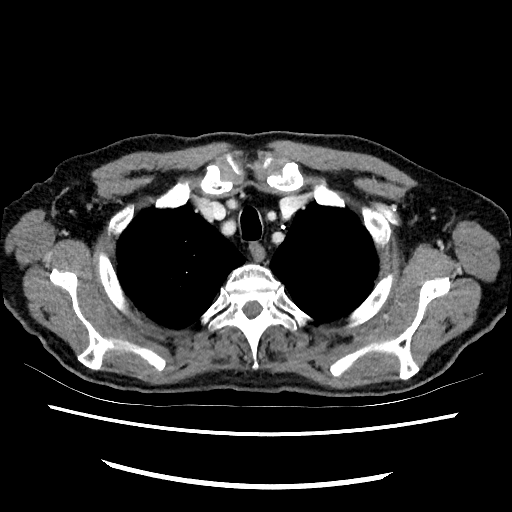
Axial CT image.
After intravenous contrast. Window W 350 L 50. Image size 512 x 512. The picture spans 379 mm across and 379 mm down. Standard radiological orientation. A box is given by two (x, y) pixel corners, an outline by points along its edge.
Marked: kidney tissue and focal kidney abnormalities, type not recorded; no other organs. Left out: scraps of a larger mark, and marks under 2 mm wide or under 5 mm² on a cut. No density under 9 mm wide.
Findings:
No kidney is on this slice, which lies about 25 cm above the level of the kidneys.